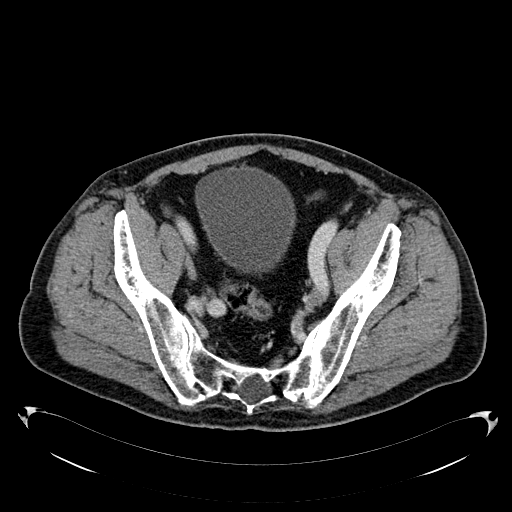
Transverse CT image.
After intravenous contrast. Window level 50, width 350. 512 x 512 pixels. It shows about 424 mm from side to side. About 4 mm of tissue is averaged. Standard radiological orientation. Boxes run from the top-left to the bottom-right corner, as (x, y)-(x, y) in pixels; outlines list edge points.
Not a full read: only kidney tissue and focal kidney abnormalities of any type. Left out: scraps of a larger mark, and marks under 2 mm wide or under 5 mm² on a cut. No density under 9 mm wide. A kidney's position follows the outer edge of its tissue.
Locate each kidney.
The slice lies below the level of the kidney, by roughly 11 cm; no kidney tissue is cut.
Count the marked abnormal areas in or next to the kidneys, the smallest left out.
None.